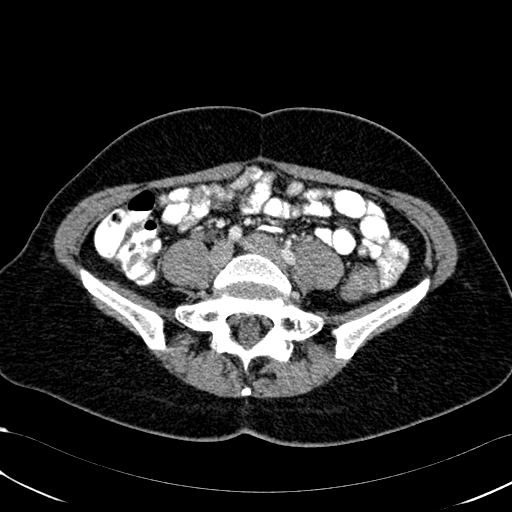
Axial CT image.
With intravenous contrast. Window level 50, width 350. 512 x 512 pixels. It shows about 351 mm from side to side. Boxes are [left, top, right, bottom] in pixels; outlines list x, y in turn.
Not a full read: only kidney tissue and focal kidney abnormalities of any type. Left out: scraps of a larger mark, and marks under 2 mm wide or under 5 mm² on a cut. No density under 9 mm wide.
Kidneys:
The slice lies below the level of the kidneys, by about 5 cm; no kidney tissue is cut.